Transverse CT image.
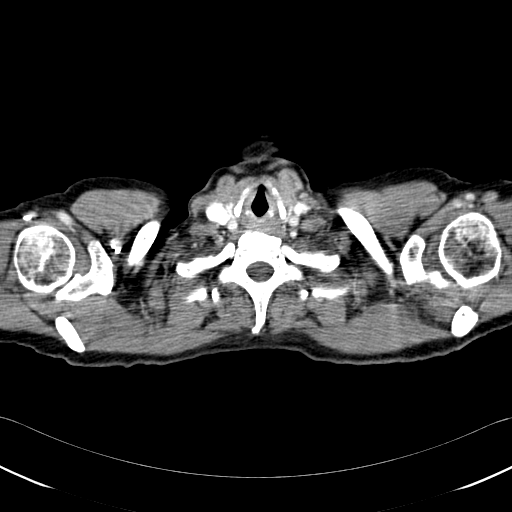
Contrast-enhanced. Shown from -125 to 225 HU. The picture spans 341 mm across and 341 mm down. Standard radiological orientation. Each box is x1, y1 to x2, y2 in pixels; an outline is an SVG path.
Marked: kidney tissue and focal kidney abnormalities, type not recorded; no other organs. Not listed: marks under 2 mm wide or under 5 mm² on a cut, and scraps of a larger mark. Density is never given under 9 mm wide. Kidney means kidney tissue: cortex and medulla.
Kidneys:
The slice lies above the level of the kidneys, by about 23 cm; no kidney tissue is cut.